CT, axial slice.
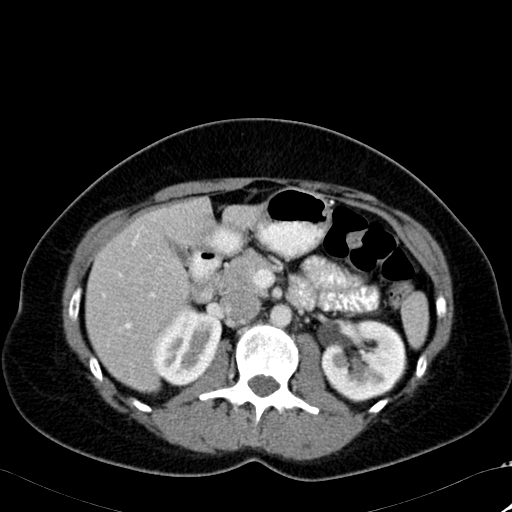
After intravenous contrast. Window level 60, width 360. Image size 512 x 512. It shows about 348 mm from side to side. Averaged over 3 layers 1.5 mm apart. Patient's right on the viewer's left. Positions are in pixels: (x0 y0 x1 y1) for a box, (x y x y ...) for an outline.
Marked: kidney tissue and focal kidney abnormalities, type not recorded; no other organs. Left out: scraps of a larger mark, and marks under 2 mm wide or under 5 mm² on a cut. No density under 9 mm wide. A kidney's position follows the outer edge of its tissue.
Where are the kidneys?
Right kidney (152 308 224 387), at the level of its upper third. Left kidney tissue: (321 320 407 403); the slice crosses its middle third.
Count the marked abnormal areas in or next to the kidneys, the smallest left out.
None.
No focal abnormality is recorded in either kidney on this cut.